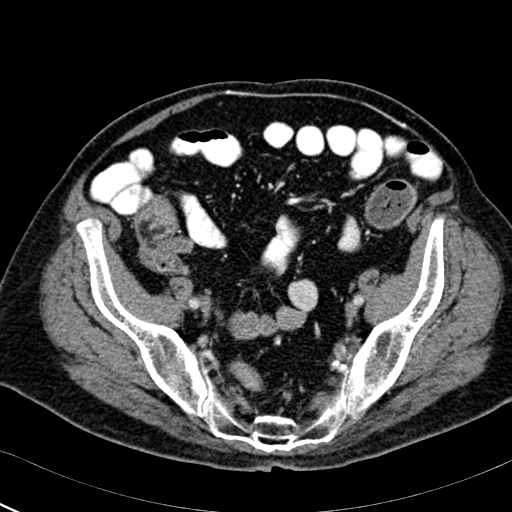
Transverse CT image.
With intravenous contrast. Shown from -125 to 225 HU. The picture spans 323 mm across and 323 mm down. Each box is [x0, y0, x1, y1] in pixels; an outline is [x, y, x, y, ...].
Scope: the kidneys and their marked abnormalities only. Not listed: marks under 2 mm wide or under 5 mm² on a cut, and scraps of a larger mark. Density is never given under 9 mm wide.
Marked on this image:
No kidney is on this slice, which lies about 9 cm below the level of the kidneys.